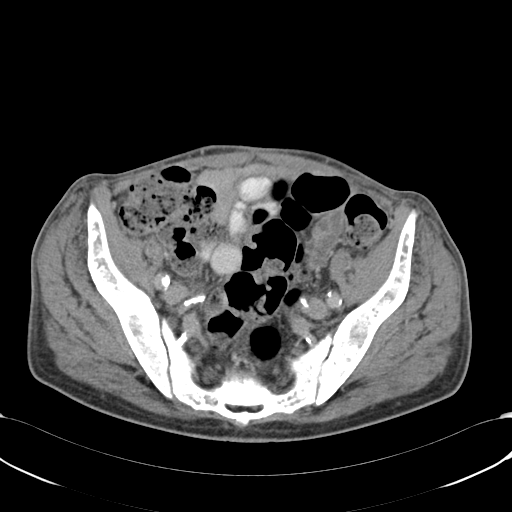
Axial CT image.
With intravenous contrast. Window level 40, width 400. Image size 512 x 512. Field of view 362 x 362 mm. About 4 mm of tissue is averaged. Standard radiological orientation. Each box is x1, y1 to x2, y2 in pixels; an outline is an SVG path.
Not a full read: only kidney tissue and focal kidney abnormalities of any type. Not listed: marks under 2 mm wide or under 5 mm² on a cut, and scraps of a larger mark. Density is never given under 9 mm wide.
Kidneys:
No kidney is on this slice, which lies roughly 9 cm below the level of the kidneys.